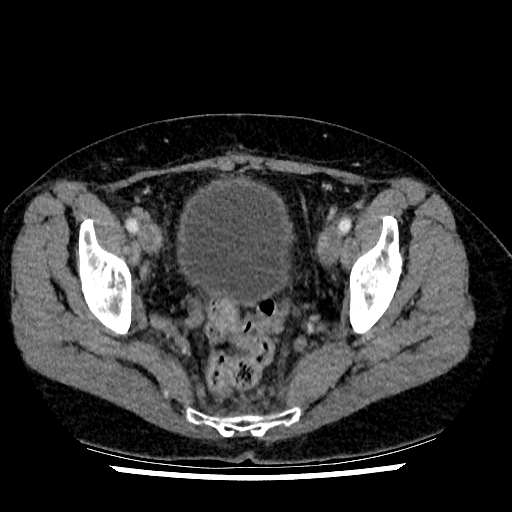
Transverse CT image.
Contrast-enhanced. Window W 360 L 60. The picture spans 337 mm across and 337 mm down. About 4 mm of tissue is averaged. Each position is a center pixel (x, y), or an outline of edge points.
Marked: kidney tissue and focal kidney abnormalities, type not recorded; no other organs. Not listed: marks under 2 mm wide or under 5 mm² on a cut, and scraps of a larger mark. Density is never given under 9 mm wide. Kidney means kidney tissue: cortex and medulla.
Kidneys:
This slice is roughly 14 cm below the level of the kidneys and shows no kidney.